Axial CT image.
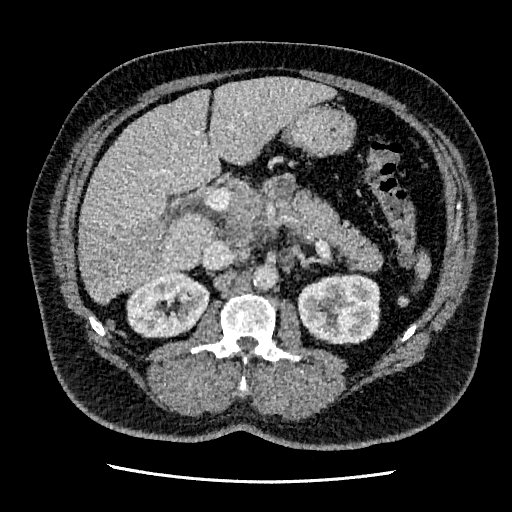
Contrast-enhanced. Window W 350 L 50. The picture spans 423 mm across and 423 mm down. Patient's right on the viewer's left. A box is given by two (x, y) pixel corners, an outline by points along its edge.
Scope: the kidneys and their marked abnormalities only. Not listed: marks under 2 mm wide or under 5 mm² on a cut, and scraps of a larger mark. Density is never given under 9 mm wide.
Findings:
Right kidney (126, 271)-(211, 340). Left kidney tissue: (296, 275)-(382, 346); the slice crosses its upper third.
No abnormality is recorded in the left kidney on this cut.